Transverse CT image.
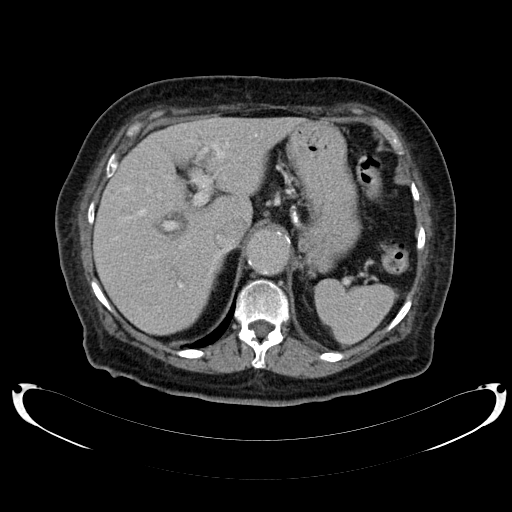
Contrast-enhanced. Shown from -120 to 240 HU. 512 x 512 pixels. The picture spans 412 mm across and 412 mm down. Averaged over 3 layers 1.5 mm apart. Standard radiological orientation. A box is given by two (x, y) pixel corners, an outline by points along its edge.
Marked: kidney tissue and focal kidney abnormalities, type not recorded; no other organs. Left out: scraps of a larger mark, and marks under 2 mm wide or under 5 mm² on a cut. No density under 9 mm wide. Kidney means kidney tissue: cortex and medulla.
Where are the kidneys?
This slice is less than 3 cm above the level of the kidneys and shows no kidney.
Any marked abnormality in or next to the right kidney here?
No.
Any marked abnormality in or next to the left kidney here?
No.